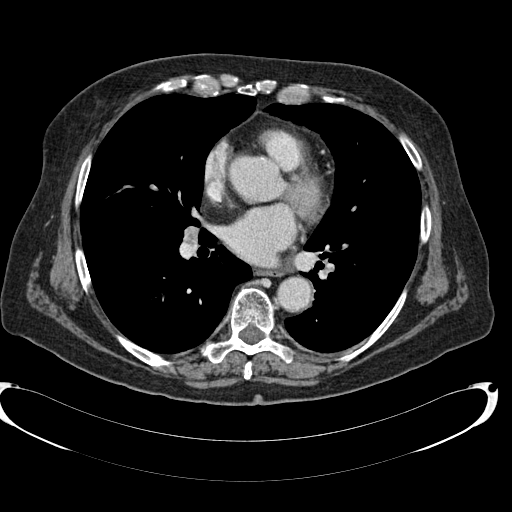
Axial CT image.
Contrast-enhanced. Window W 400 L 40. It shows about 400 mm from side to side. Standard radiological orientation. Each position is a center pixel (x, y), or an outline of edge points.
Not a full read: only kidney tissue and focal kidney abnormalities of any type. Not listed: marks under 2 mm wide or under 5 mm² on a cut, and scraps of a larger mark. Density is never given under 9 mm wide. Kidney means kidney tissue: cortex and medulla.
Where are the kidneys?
No kidney is on this slice, which lies about 13 cm above the level of the kidneys.
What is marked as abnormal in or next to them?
None.